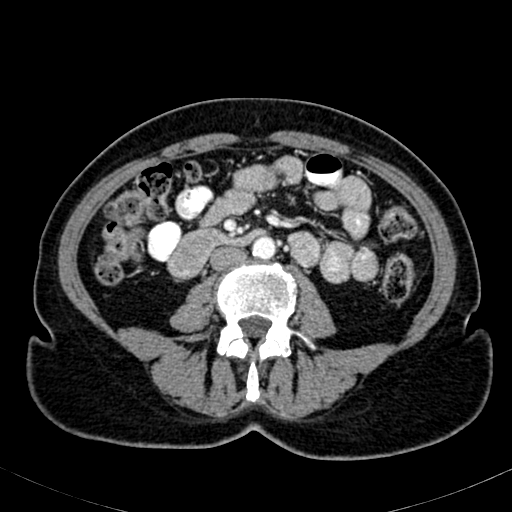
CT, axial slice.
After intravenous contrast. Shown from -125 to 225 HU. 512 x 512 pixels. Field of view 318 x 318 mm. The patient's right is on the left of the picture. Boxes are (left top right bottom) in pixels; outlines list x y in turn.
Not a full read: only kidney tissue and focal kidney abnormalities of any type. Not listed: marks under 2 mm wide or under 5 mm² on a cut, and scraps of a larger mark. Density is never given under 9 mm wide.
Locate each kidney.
This slice is less than 3 cm below the level of the kidneys and shows no kidney.
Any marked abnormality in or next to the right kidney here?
No.
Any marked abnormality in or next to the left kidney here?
No.